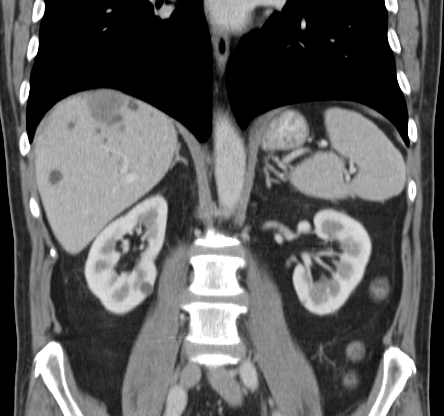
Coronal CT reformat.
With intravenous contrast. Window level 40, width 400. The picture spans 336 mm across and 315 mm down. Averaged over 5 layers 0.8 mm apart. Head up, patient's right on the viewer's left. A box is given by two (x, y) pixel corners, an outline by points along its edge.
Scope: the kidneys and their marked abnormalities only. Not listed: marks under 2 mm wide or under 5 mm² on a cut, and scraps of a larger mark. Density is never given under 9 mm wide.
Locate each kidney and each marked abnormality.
Right kidney tissue: outline (156, 195) (163, 197) (167, 202) (168, 217) (167, 224) (165, 227) (164, 243) (155, 259) (155, 281) (153, 286) (147, 281) (144, 281) (142, 283) (141, 290) (145, 297) (139, 305) (133, 310) (125, 314) (114, 314) (107, 310) (101, 300) (90, 290) (87, 283) (85, 267) (90, 249) (97, 236) (109, 224) (128, 213) (141, 202). The left renal parenchyma is at (290, 208)-(373, 319).
12 by 9 mm lesion of the right kidney, medial part, at (140, 280)-(154, 296). Lesion of the left kidney, at (300, 298)-(307, 306); under 5 mm on this cut.
Impression: two marked lesions on this image.